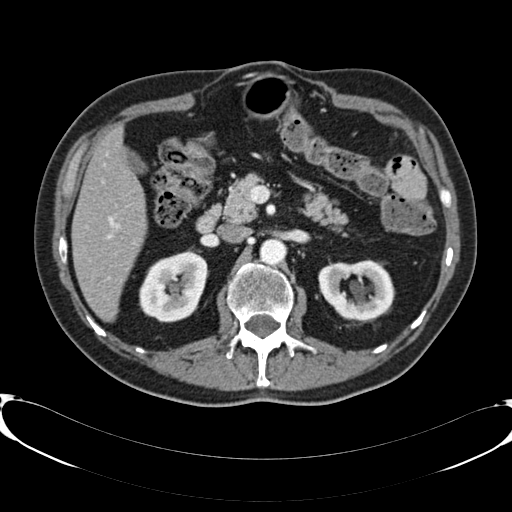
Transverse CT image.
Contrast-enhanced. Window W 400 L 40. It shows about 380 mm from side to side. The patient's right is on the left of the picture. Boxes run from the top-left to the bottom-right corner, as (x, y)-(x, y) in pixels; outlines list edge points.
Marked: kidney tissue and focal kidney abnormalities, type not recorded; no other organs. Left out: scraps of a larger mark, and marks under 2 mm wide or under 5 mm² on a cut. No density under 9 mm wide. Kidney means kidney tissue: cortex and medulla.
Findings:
Right kidney tissue: (138, 250)-(209, 323); the slice crosses its upper pole. Left kidney tissue: (317, 258)-(395, 323).
No focal abnormality is recorded in either kidney on this cut.